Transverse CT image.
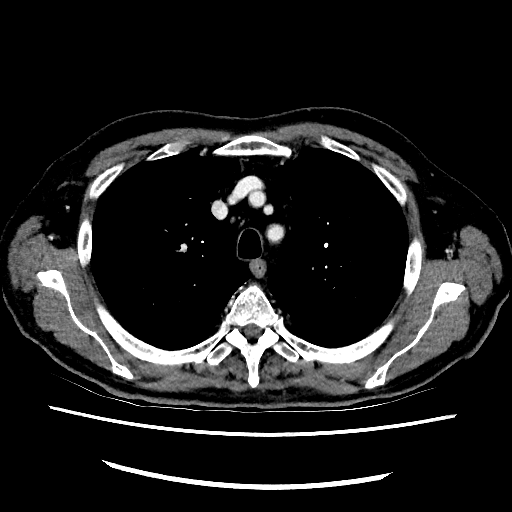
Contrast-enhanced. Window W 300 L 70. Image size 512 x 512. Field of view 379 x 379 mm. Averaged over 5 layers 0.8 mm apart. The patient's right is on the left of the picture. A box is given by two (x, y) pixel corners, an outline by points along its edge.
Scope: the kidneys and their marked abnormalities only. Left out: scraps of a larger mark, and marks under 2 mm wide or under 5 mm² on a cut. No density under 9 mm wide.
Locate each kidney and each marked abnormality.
The slice lies above the level of the kidneys, by roughly 21 cm; no kidney tissue is cut.